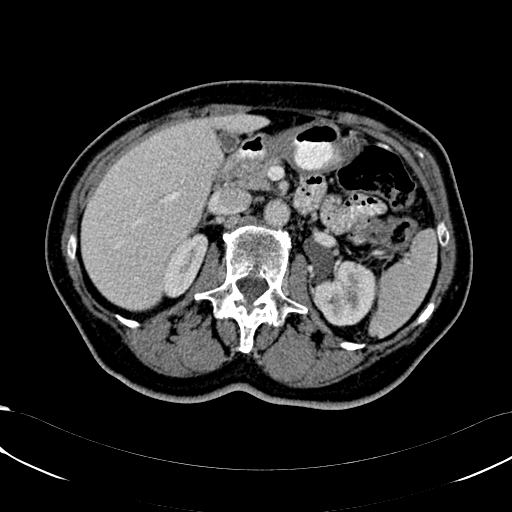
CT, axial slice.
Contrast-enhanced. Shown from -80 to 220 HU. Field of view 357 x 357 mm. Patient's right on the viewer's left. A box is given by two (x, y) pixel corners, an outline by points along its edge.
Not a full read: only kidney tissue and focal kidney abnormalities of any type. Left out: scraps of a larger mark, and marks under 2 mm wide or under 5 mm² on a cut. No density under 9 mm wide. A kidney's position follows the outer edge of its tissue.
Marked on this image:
Right kidney tissue: outline (195, 235) (204, 235) (205, 237) (207, 237) (208, 245) (207, 252) (204, 256) (204, 260) (202, 261) (201, 267) (198, 269) (198, 272) (196, 273) (192, 284) (186, 289) (184, 293) (172, 297) (166, 294) (161, 285) (163, 271) (165, 270) (166, 265) (168, 264) (174, 252) (178, 249) (179, 245) (183, 244) (185, 241) (190, 240), cut through its upper third. Left kidney tissue: outline (346, 261) (356, 262) (357, 264) (363, 265) (373, 274) (374, 280) (376, 281) (376, 297) (374, 298) (373, 307) (370, 309) (369, 313) (364, 317) (363, 320) (361, 320) (359, 323) (352, 324) (351, 326) (336, 326) (335, 324) (330, 323) (324, 316) (323, 312) (317, 307) (316, 302) (314, 301) (313, 293) (318, 284) (323, 283) (324, 281) (335, 281) (337, 279) (336, 276) (338, 265); the slice crosses its upper third.
No focal abnormality is marked in either kidney on this image.